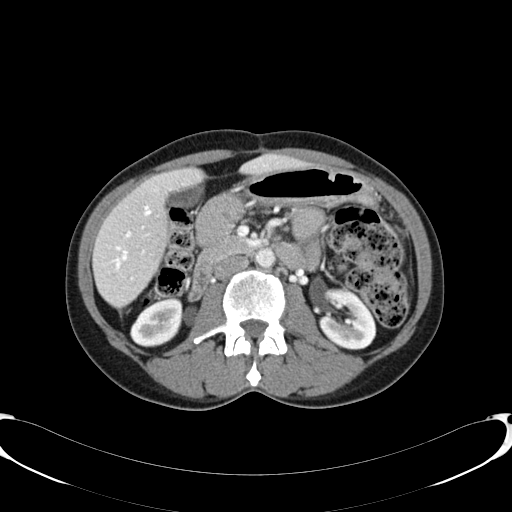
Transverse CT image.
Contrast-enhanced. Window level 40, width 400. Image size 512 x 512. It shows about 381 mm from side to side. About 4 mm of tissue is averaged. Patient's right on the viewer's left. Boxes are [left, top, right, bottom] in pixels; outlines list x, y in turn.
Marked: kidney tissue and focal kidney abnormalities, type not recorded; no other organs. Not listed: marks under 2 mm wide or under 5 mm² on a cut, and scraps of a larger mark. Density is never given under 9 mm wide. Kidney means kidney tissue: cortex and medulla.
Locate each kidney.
Right kidney tissue: outline [171, 298, 179, 300, 181, 304, 181, 321, 180, 327, 177, 330, 176, 335, 167, 343, 161, 345, 137, 344, 131, 336, 131, 329, 134, 323, 136, 322, 138, 316, 146, 308, 154, 305, 156, 302, 170, 300]; the slice crosses its lower pole. Left kidney tissue: outline [329, 290, 344, 290, 345, 292, 355, 294, 370, 310, 371, 315, 374, 318, 376, 337, 368, 347, 361, 349, 349, 349, 340, 347, 339, 345, 333, 343, 330, 339, 328, 339, 325, 336, 323, 330, 320, 327, 320, 320, 324, 316, 335, 318, 338, 323, 342, 324, 346, 323, 348, 325, 351, 323, 352, 320, 351, 314, 344, 306, 342, 306, 341, 304, 331, 304, 327, 297], cut through its mid portion.
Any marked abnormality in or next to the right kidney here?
No. The right kidney shows no marked lesion here.
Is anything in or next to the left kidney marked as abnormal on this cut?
No. No focal abnormality is marked in the left kidney on this image.